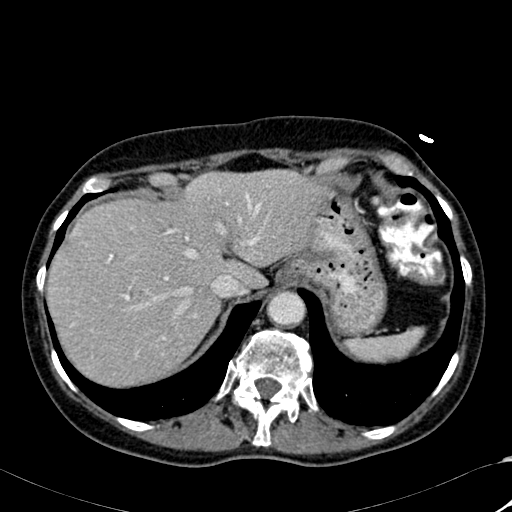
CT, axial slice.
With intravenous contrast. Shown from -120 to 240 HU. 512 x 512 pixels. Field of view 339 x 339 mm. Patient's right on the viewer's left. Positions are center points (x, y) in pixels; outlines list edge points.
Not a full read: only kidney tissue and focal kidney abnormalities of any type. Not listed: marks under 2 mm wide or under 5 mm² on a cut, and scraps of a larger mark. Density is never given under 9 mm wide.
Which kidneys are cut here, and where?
No kidney is on this slice, which lies less than 3 cm above the level of the kidney.
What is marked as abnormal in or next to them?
None.